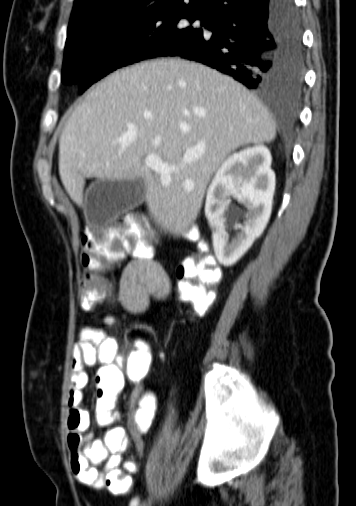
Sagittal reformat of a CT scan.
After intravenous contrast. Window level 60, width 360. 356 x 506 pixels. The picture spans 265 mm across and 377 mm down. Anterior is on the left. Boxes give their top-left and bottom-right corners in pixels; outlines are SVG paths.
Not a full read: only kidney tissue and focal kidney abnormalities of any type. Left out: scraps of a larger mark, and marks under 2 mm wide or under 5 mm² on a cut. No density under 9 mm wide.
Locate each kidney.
The right renal parenchyma is at x1=203 y1=144 x2=278 y2=268.
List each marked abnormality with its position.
The right kidney shows no marked focal abnormality here.